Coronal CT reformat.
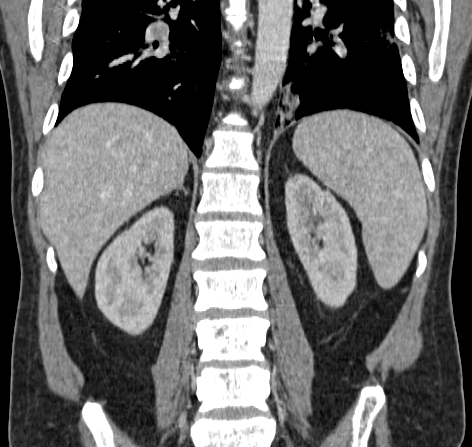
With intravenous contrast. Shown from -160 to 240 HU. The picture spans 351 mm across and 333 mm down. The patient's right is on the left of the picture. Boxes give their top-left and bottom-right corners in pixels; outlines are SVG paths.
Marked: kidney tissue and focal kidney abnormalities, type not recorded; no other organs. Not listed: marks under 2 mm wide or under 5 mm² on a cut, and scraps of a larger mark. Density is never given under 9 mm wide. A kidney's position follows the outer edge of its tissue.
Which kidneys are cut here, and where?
The right renal parenchyma is at x1=93 y1=204 x2=176 y2=337. Left kidney tissue: x1=283 y1=171 x2=360 y2=310.
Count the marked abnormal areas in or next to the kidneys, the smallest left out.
None.
No abnormality is recorded in either kidney on this cut.